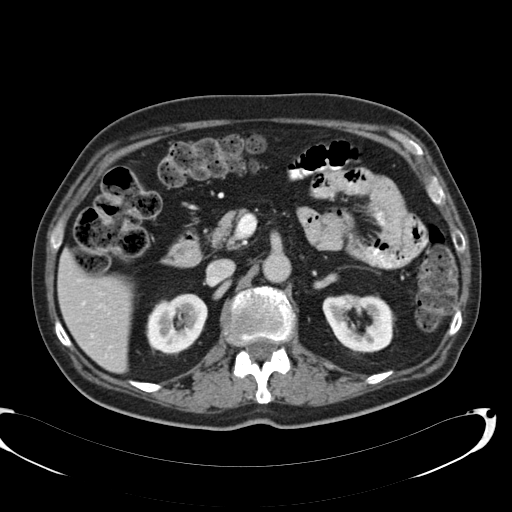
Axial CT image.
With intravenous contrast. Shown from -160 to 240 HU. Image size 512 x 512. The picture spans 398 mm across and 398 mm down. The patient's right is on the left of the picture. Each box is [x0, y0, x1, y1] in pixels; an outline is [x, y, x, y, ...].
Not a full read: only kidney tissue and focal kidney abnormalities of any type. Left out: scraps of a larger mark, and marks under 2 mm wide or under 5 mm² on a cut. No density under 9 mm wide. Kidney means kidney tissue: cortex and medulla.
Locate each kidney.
The right renal parenchyma is at [145, 292, 209, 356]; the slice crosses its upper third. The left renal parenchyma is at [321, 293, 395, 354].
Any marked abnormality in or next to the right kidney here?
No. No focal abnormality is marked in the right kidney on this image.
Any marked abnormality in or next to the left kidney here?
No. No abnormality is recorded in the left kidney on this cut.